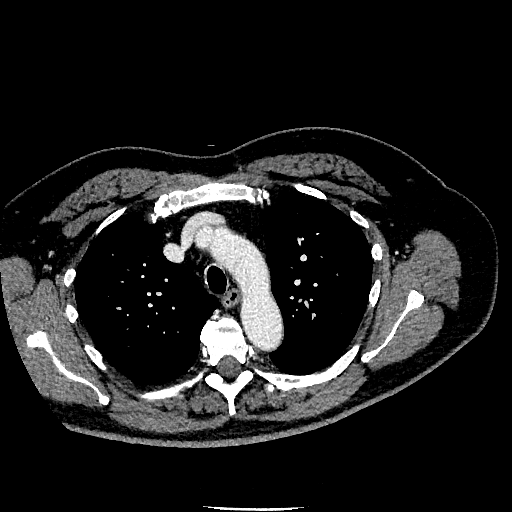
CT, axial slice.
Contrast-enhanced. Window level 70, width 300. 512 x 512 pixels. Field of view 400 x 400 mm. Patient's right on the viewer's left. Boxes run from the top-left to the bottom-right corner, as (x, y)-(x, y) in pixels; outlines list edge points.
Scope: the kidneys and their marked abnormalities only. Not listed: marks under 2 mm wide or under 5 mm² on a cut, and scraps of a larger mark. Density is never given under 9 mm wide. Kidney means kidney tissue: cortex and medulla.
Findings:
This slice is about 17 cm above the level of the kidney and shows no kidney.